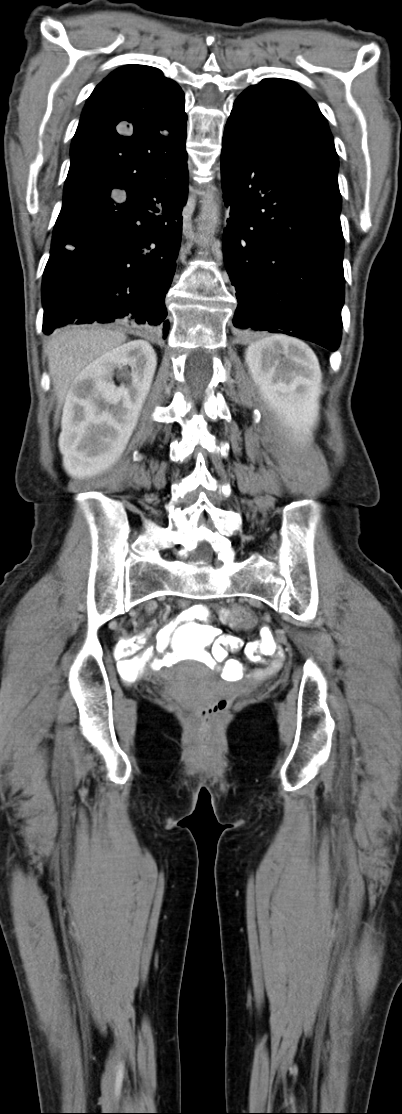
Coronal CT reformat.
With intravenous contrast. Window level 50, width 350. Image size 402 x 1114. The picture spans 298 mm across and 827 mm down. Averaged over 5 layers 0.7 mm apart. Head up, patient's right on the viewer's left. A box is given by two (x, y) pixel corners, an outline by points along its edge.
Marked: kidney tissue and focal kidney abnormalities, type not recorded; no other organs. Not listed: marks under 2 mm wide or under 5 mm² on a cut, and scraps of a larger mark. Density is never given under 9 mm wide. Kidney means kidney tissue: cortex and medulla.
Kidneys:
Right kidney (57, 336)-(158, 481). Left kidney tissue: (243, 333)-(324, 442).
22 x 17 mm focal abnormality of the right kidney, lateral interpolar region, outline (84, 380) (95, 381) (96, 383) (96, 390) (95, 390) (101, 393) (103, 403) (92, 403) (89, 399) (80, 399) (75, 395) (76, 393) (87, 393) (94, 392) (85, 390) (82, 387) (82, 381); attenuation near 70 HU, darker than the nearby kidney tissue (about 125 HU).
No focal abnormality is marked in the left kidney on this image.